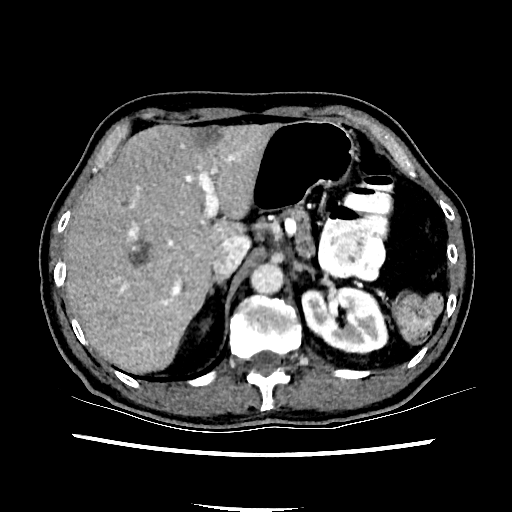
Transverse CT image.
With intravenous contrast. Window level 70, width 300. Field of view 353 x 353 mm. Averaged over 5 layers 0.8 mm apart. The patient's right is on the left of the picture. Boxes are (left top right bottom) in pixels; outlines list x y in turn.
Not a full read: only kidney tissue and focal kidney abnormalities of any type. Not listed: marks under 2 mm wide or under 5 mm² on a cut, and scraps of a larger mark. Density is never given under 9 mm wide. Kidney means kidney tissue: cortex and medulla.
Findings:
The right renal parenchyma is at (200 321 209 333). Left kidney tissue: (300 285 389 355), at the level of its middle third.
No focal abnormality is marked in either kidney on this image.